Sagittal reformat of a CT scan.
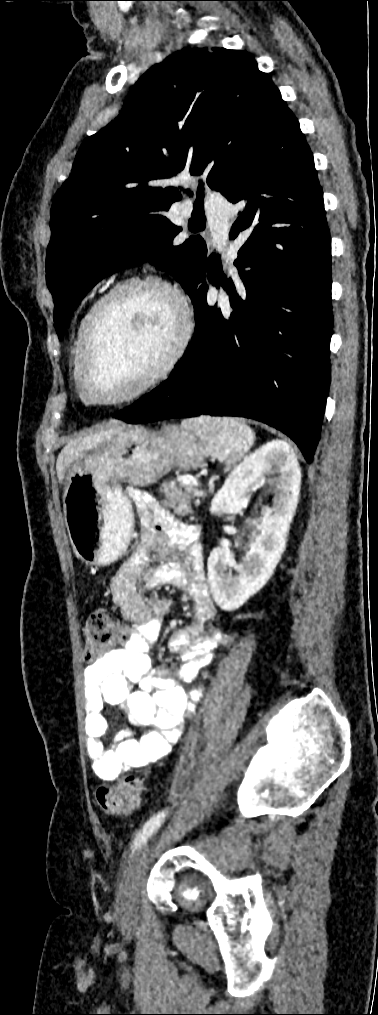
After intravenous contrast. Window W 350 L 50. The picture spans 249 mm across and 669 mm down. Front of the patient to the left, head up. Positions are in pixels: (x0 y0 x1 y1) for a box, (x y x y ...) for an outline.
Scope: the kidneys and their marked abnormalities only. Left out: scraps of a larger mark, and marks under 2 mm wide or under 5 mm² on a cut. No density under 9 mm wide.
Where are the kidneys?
Left kidney tissue: (206 437 304 614).
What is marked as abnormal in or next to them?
No focal abnormality is marked in the left kidney on this image.